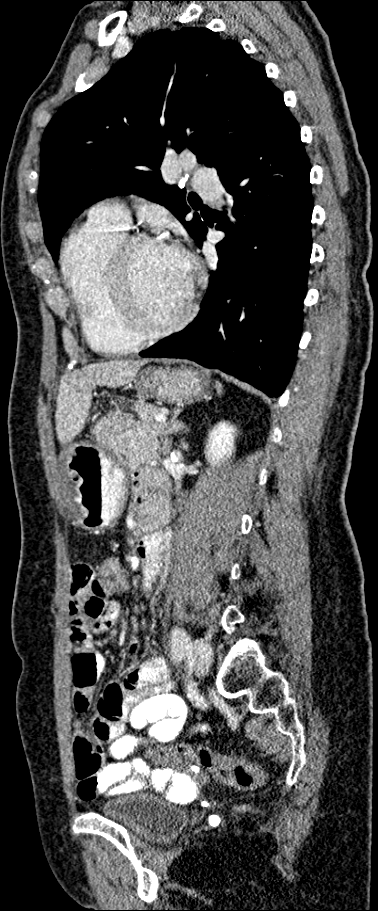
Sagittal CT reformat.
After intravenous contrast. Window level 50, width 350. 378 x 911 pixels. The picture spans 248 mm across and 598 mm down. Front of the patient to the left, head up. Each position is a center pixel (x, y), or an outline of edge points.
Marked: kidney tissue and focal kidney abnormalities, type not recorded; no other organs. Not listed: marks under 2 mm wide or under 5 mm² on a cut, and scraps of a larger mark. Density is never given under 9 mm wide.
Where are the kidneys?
Left kidney tissue: outline (223, 422) (235, 424) (235, 427) (239, 430) (236, 437) (236, 440) (233, 444) (233, 451) (228, 459) (224, 462) (213, 463) (207, 459) (208, 443) (210, 441) (210, 436) (213, 433) (213, 424).
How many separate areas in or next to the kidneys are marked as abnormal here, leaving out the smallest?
None.
The left kidney shows no marked abnormality here.